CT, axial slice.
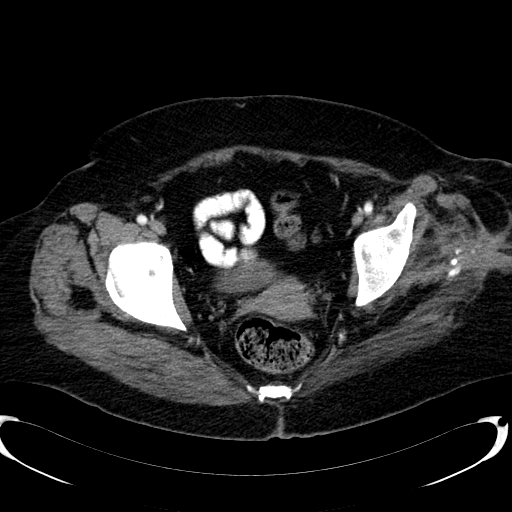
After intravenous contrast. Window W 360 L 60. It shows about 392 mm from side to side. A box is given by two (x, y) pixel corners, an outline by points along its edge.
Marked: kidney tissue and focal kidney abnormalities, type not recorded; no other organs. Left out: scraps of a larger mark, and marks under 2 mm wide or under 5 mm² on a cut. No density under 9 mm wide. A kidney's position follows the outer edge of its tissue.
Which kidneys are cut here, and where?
No kidney is on this slice, which lies about 17 cm below the level of the kidneys.
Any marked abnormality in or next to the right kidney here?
No.
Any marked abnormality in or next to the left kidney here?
No.